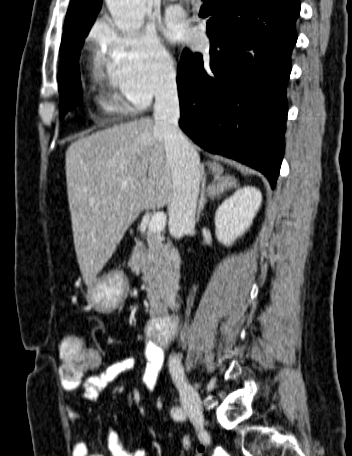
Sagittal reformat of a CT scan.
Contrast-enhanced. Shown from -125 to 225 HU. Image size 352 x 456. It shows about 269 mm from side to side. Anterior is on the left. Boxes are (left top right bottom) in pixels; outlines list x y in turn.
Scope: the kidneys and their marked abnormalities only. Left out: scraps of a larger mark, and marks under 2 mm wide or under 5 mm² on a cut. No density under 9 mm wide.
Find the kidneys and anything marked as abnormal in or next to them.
Right kidney (214 184 264 247).
No lesion is recorded in the right kidney on this cut.